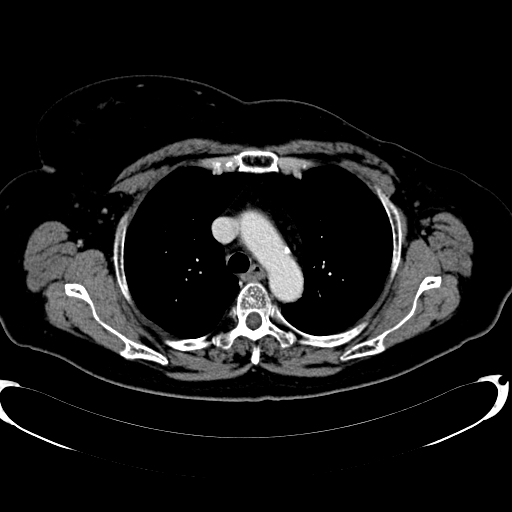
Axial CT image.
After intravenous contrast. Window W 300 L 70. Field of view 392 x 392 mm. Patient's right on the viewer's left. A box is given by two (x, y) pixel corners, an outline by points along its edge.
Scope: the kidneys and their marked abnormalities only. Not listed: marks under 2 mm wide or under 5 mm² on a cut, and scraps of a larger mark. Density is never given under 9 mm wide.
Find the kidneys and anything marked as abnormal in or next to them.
The slice lies above the level of the kidneys, by about 17 cm; no kidney tissue is cut.